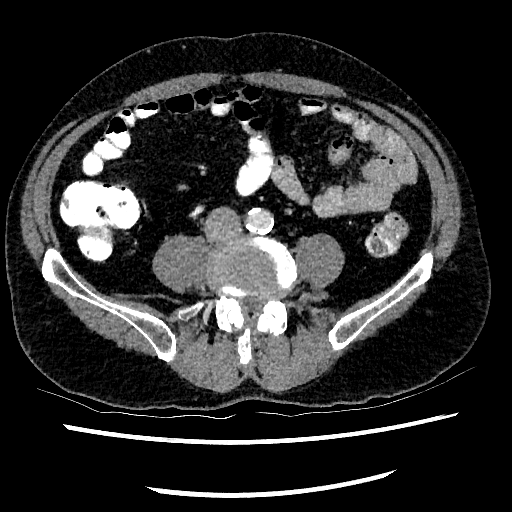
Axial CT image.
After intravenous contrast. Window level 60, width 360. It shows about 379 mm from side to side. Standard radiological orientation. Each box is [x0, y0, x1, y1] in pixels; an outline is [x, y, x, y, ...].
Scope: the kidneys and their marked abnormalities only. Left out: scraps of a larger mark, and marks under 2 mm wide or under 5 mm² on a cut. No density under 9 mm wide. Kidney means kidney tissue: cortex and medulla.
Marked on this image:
The slice lies below the level of the kidneys, by roughly 5 cm; no kidney tissue is cut.